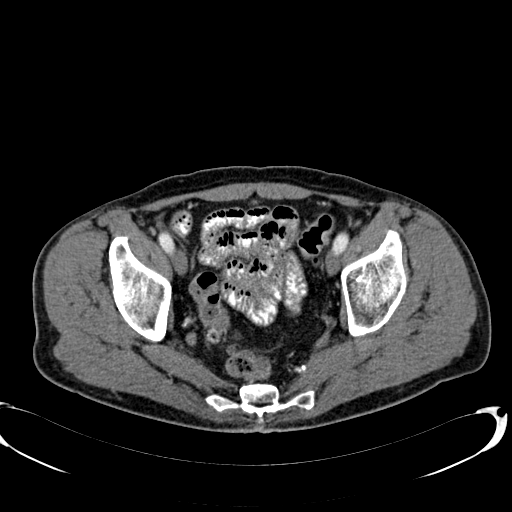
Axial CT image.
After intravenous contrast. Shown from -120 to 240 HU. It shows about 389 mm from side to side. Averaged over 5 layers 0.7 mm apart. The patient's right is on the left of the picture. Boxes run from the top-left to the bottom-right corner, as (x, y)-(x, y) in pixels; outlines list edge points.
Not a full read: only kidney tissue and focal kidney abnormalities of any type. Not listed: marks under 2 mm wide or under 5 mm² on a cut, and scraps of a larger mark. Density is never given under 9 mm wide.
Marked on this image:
No kidney is on this slice, which lies about 13 cm below the level of the kidney.